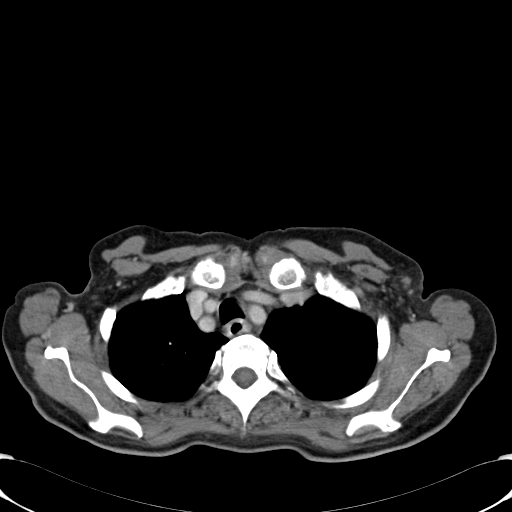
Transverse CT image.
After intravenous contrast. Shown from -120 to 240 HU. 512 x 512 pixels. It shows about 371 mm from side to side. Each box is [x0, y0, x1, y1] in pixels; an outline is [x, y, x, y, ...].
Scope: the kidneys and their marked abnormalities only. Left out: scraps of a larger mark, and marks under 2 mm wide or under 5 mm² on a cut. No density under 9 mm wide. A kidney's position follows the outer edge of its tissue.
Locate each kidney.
The slice lies above the level of the kidneys, by roughly 26 cm; no kidney tissue is cut.
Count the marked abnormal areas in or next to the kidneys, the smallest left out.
None.